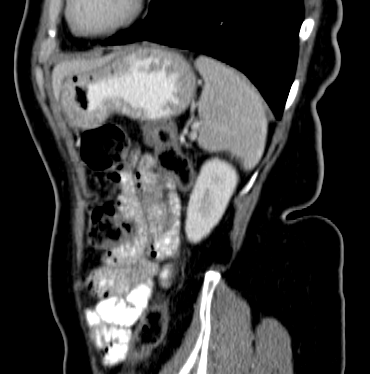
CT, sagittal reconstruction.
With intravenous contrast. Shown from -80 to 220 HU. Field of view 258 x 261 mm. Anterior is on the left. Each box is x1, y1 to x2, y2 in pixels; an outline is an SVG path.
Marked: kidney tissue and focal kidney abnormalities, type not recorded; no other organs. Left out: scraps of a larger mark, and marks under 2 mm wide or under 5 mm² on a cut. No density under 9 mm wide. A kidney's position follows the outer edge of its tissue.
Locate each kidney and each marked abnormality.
Left kidney x1=183 y1=157 x2=240 y2=245.
The left kidney shows no marked lesion here.